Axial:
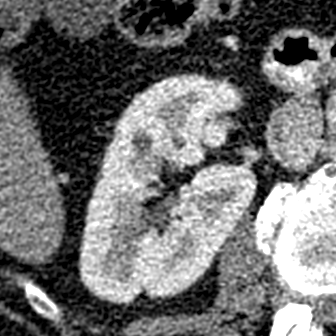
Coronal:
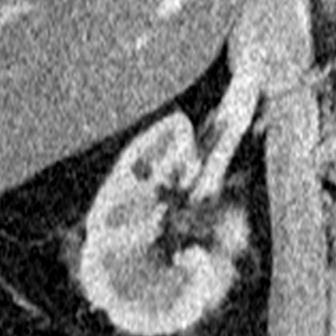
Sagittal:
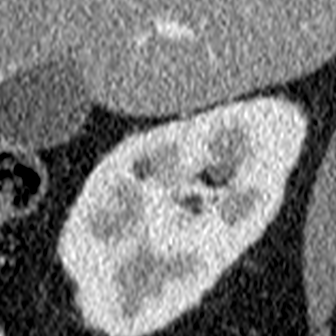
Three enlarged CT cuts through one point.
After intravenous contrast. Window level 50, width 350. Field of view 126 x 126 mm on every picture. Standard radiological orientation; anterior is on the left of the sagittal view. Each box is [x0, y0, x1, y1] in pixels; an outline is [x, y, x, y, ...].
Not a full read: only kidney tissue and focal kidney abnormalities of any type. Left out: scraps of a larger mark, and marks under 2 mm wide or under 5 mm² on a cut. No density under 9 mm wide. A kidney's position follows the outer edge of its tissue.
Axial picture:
Right kidney tissue: outline [175, 78, 197, 78, 199, 80, 209, 80, 221, 87, 227, 87, 231, 91, 238, 94, 238, 108, 236, 110, 214, 110, 203, 121, 193, 127, 193, 148, 189, 144, 189, 134, 187, 134, 185, 161, 185, 136, 184, 134, 177, 142, 174, 129, 172, 129, 172, 152, 163, 164, 163, 174, 160, 171, 146, 187, 144, 191, 144, 207, 150, 213, 151, 218, 157, 226, 162, 231, 166, 230, 172, 224, 172, 211, 174, 209, 176, 199, 176, 220, 178, 223, 183, 214, 183, 192, 181, 188, 188, 185, 201, 172, 211, 168, 244, 168, 248, 170, 253, 175, 253, 195, 251, 197, 251, 204, 245, 210, 244, 219, 228, 235, 210, 262, 189, 283, 177, 292, 163, 298, 155, 298, 147, 294, 141, 294, 133, 300, 110, 300, 108, 298, 95, 296, 93, 292, 86, 287, 82, 278, 82, 248, 86, 239, 86, 211, 91, 204, 91, 200, 99, 186, 102, 174, 106, 168, 106, 162, 108, 160, 108, 145, 112, 139, 112, 134, 116, 130, 119, 121, 127, 114, 123, 111, 128, 110, 153, 87].
- 0.9 x 0.8 cm focal abnormality of the right kidney, anterior part, at [129, 127, 155, 155].
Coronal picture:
Right kidney tissue: outline [174, 110, 180, 110, 190, 118, 189, 141, 193, 148, 193, 175, 190, 176, 188, 174, 185, 167, 183, 166, 177, 169, 176, 165, 174, 163, 173, 164, 171, 182, 167, 188, 162, 190, 161, 194, 162, 201, 165, 206, 165, 217, 153, 235, 149, 245, 149, 247, 154, 253, 153, 259, 156, 262, 170, 264, 175, 257, 180, 257, 190, 249, 199, 249, 205, 253, 219, 252, 224, 242, 231, 241, 234, 238, 234, 223, 241, 222, 238, 248, 233, 253, 226, 267, 224, 269, 217, 270, 215, 273, 216, 276, 228, 279, 222, 282, 215, 299, 204, 307, 191, 328, 170, 333, 131, 333, 128, 330, 120, 329, 101, 308, 94, 305, 87, 297, 78, 278, 78, 266, 82, 246, 88, 232, 91, 207, 95, 203, 95, 199, 108, 174, 139, 138, 152, 129, 162, 118, 169, 117].
1.0 x 0.8 cm focal abnormality of the right kidney, at [130, 155, 154, 183].
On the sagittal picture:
Right kidney tissue: outline [256, 98, 272, 98, 287, 102, 290, 105, 300, 109, 303, 115, 300, 145, 298, 148, 298, 168, 288, 176, 283, 193, 283, 200, 262, 224, 261, 233, 240, 252, 238, 257, 225, 266, 215, 276, 205, 293, 200, 294, 182, 313, 178, 314, 160, 329, 153, 329, 147, 333, 139, 333, 134, 335, 112, 335, 110, 332, 106, 330, 86, 328, 82, 316, 82, 303, 85, 295, 85, 289, 82, 286, 73, 283, 71, 272, 59, 246, 72, 219, 72, 212, 77, 207, 80, 198, 85, 192, 97, 167, 117, 150, 139, 136, 185, 120, 193, 120, 224, 104, 239, 104].
- Focal abnormality of the right kidney, anterior part, 1.0 x 0.9 cm, at [128, 155, 155, 183].
The focal abnormality at [129, 127, 155, 155] (axial), [130, 155, 154, 183] (coronal) and [128, 155, 155, 183] (sagittal) is one and the same: right kidney, transverse 8 mm, AP 9 mm, craniocaudal 9 mm.